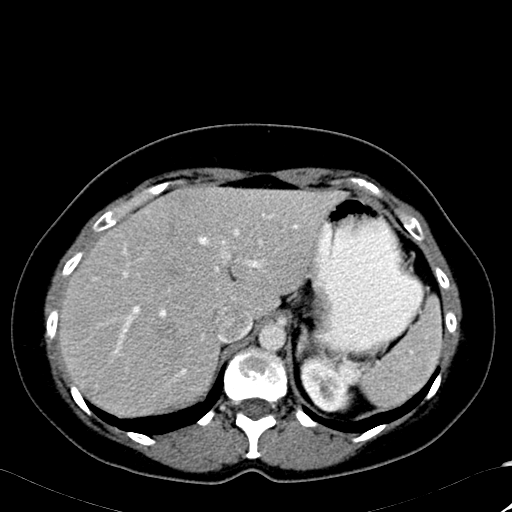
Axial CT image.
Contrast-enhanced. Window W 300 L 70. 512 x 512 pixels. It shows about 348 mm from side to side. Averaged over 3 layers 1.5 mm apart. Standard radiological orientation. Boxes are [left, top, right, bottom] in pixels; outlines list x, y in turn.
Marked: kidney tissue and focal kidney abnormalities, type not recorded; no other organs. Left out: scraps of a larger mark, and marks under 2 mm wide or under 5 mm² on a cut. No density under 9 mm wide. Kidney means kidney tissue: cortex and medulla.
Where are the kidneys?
No right kidney on this image. Left kidney tissue: outline [314, 358, 327, 359, 334, 364, 334, 366, 338, 372, 345, 362, 353, 364, 356, 368, 358, 379, 355, 383, 348, 385, 346, 387, 346, 406, 342, 409, 334, 412, 321, 409, 305, 389, 301, 376, 303, 364, 309, 359], at the level of its upper pole.
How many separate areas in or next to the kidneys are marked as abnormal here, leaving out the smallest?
None.
The left kidney shows no marked abnormality here.